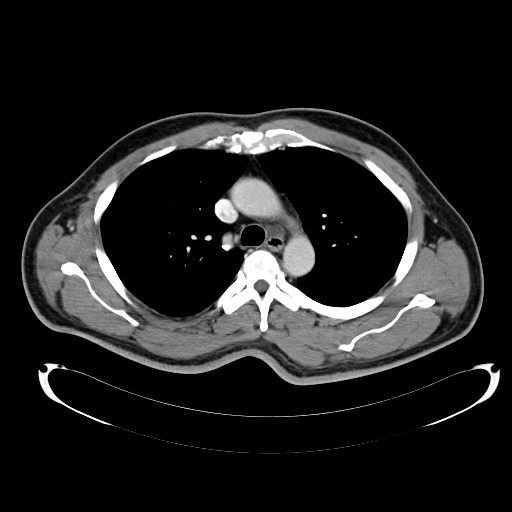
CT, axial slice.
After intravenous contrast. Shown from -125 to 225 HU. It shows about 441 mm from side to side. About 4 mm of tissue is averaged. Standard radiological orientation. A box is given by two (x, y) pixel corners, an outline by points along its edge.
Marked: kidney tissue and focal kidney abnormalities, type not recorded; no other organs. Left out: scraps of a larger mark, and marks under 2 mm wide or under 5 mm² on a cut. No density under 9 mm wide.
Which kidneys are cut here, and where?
No kidney is on this slice, which lies about 17 cm above the level of the kidneys.
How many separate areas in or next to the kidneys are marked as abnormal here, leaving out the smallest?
None.